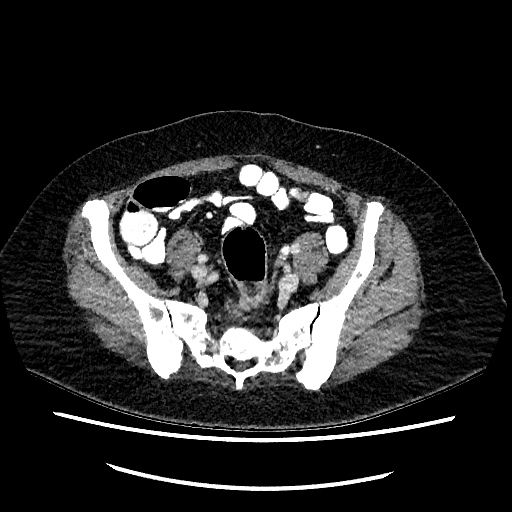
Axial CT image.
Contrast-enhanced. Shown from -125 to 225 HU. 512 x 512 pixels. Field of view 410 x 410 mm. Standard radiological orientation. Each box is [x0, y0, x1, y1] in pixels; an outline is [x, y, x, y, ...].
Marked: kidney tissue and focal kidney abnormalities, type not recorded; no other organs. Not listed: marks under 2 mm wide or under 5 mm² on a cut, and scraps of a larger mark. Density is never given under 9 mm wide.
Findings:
This slice is about 4 cm below the level of the kidneys and shows no kidney.